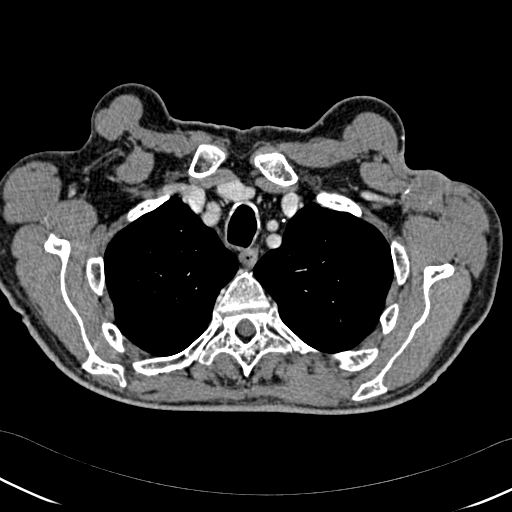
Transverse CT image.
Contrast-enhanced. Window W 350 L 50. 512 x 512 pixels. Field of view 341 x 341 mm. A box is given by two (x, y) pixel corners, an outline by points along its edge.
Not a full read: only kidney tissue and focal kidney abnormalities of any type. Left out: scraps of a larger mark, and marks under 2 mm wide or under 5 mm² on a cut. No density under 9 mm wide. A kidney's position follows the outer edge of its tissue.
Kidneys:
This slice is roughly 21 cm above the level of the kidneys and shows no kidney.